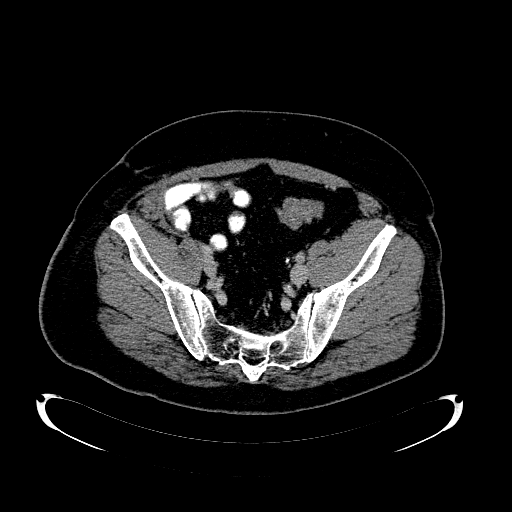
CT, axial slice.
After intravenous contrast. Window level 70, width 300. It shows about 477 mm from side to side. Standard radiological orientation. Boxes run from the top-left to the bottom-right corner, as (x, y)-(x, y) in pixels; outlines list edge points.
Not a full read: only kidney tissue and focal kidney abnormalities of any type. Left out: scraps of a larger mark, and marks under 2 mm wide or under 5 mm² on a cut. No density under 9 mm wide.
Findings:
This slice is roughly 13 cm below the level of the kidneys and shows no kidney.